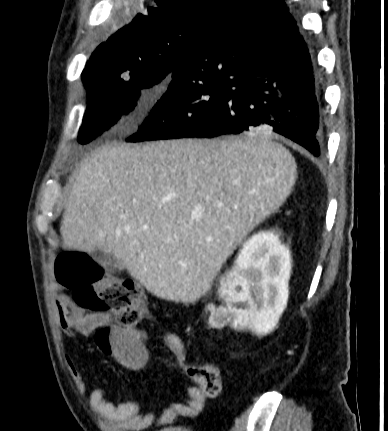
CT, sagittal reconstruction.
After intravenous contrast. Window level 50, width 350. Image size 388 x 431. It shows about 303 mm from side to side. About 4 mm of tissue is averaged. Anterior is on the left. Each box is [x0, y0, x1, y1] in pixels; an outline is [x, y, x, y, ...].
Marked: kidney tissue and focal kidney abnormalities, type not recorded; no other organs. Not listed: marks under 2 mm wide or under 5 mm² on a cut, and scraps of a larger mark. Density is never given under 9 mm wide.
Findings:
Right kidney tissue: outline [270, 230, 274, 230, 279, 233, 281, 241, 285, 245, 287, 245, 290, 250, 290, 278, 287, 300, 285, 308, 275, 328, 273, 331, 269, 333, 257, 334, 251, 331, 239, 330, 229, 324, 223, 324, 220, 326, 211, 324, 211, 313, 209, 307, 211, 305, 216, 307, 220, 305, 220, 278, 233, 265, 241, 247, 251, 236, 261, 231].
| Finding | Site and notes | Size | Density | Location |
|---|---|---|---|---|
| focal abnormality, right kidney | - | 15 x 5 mm | - | [214, 314, 236, 323] |
| focal abnormality, right kidney | seen only at its margin on this cut | - | - | [231, 300, 249, 311] |